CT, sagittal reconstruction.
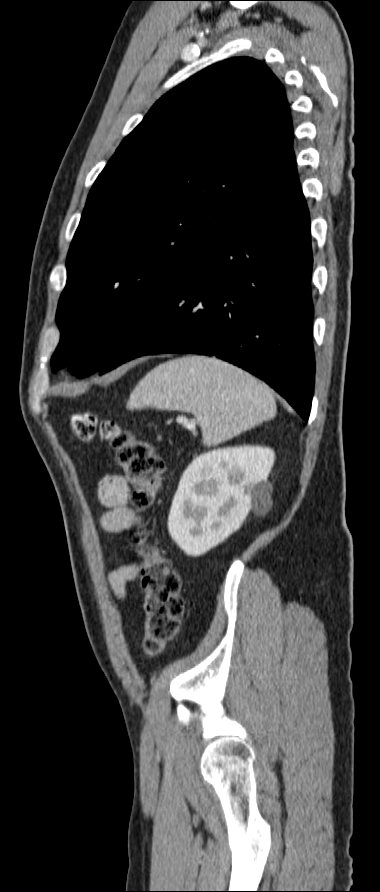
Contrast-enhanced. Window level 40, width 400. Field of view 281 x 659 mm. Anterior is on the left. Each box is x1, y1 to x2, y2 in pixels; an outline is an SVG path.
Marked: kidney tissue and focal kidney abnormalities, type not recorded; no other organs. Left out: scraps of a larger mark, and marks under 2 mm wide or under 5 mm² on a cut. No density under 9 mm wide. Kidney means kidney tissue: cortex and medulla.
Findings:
Left kidney tissue: outline M225 447H268L273 451L275 455L273 468L268 477L267 482H259L256 486H252L250 488L251 506L256 510V513L251 512L246 518L244 524L235 533H232L220 545L204 553L200 557H189L175 543L171 537V534L168 529L169 511L181 476L189 463L198 455H201L206 451H215L217 449H223Z.
The left kidney has a lesion of 2.6 x 2.0 cm, posterior middle third, at x1=249 y1=481 x2=273 y2=517; average density 20 HU, close to water in density, lower than the kidney tissue beside it (about 140 HU).